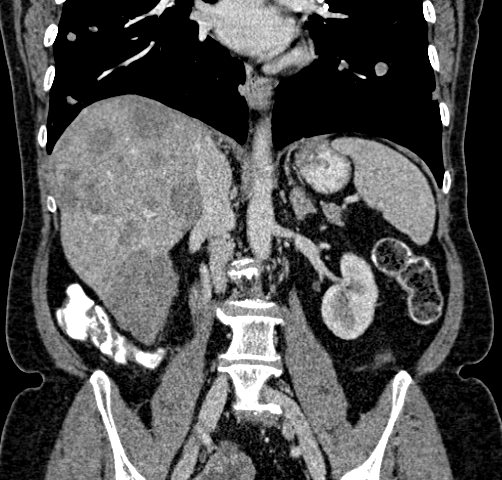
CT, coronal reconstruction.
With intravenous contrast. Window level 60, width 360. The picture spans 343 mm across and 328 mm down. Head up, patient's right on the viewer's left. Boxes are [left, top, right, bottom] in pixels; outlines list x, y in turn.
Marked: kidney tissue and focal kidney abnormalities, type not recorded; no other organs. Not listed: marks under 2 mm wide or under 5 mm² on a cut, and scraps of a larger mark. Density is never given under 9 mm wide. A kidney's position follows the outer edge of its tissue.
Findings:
No right kidney on this image. Left kidney [320, 251, 379, 342].
No focal lesion is recorded in the left kidney on this cut.